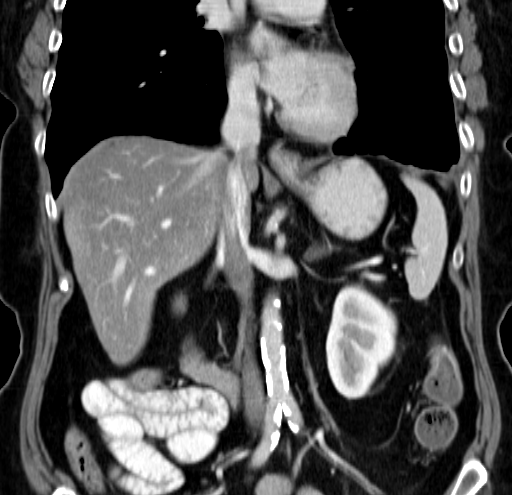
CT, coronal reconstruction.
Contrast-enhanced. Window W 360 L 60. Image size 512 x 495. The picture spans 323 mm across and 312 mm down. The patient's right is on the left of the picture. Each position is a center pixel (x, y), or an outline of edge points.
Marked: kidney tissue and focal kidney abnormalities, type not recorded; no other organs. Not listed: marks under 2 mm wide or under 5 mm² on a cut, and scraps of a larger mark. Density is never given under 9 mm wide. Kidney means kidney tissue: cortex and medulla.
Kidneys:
The right kidney is not seen on this cut. Left kidney tissue: outline (347, 288) (360, 289) (369, 296) (374, 298) (393, 315) (396, 324) (394, 334) (394, 347) (392, 353) (380, 366) (374, 380) (368, 387) (367, 391) (357, 399) (349, 399) (339, 392) (332, 380) (332, 375) (328, 368) (326, 356) (326, 341) (328, 333) (331, 328) (336, 300) (340, 292).
No abnormality is recorded in the left kidney on this cut.